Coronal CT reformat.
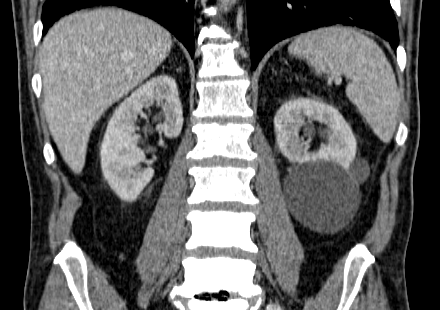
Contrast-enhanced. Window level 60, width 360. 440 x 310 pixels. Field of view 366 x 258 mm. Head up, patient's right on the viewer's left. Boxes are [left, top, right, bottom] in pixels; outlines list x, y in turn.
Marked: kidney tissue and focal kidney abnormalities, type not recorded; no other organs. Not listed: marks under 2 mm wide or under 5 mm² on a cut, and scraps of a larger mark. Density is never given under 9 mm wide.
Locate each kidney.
Right kidney [98, 72, 185, 204]. Left kidney tissue: outline [306, 97, 309, 99, 316, 99, 318, 101, 321, 101, 332, 106, 340, 112, 349, 124, 356, 144, 356, 154, 355, 160, 347, 170, 344, 168, 341, 168, 338, 164, 330, 161, 310, 161, 307, 163, 298, 164, 297, 161, 289, 160, 281, 150, 275, 137, 274, 117, 280, 106, 287, 101, 290, 101, 292, 99, 304, 99].
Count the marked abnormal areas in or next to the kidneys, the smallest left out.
One.
Focal abnormality of the left kidney, 78 mm, outline [355, 159, 366, 159, 369, 164, 370, 171, 367, 180, 359, 187, 361, 202, 359, 209, 353, 220, 346, 227, 336, 233, 327, 234, 316, 233, 304, 227, 295, 220, 289, 213, 283, 200, 283, 187, 285, 183, 284, 181, 286, 179, 285, 175, 290, 172, 291, 168, 298, 164, 302, 164, 304, 162, 308, 162, 311, 160, 329, 160, 337, 164, 340, 164, 343, 168, 347, 169]; mean about 5 HU, close to water in density, hypodense to the adjacent parenchyma (115 HU).
No focal abnormality is marked in the right kidney on this image.